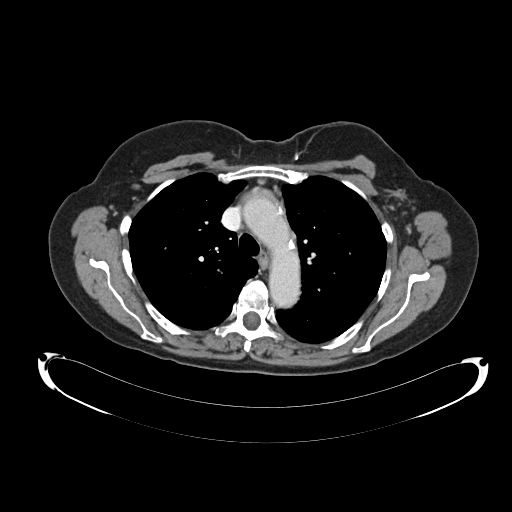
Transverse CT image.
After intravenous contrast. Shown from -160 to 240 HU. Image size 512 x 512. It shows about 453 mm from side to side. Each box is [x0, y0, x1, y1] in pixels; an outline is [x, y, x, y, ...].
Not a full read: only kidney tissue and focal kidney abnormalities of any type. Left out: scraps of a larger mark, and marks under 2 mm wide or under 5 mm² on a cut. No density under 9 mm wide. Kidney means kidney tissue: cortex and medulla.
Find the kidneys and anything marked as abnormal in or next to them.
This slice is roughly 19 cm above the level of the kidneys and shows no kidney.